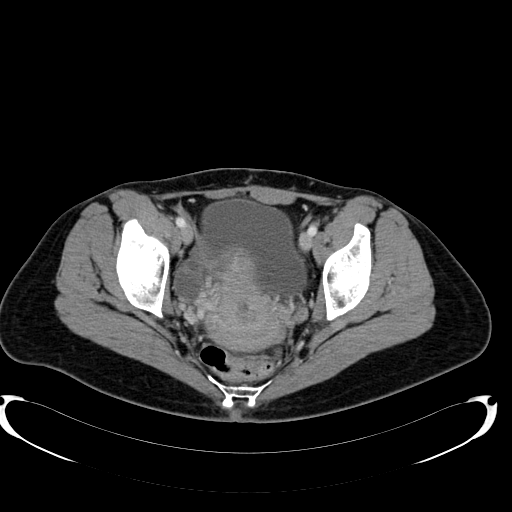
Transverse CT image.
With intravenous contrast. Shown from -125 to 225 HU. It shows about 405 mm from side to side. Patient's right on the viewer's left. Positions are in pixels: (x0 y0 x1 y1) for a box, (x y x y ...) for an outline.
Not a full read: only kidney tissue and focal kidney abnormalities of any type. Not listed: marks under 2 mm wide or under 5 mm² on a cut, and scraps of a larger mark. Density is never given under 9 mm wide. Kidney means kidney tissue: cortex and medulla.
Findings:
This slice is roughly 15 cm below the level of the kidney and shows no kidney.